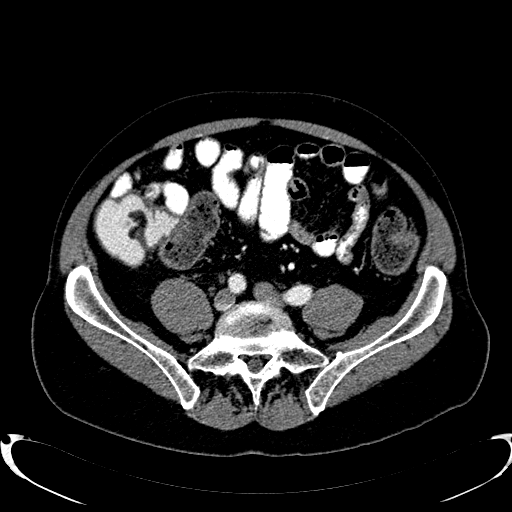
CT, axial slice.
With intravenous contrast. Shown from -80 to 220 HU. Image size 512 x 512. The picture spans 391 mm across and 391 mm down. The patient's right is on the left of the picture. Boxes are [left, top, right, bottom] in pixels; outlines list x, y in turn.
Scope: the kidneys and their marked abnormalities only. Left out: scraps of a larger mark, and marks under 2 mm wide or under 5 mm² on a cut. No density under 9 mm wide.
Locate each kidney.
No kidney is on this slice, which lies roughly 5 cm below the level of the kidney.
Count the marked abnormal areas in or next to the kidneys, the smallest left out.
None.